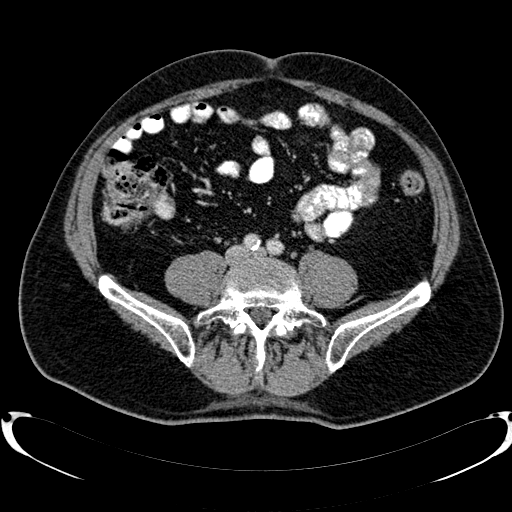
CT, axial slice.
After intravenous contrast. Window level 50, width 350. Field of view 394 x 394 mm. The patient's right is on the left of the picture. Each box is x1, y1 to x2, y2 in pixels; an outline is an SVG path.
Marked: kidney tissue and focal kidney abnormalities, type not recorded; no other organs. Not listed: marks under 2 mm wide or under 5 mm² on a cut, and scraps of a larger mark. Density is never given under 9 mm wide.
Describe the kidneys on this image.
No kidney is on this slice, which lies roughly 4 cm below the level of the kidneys.